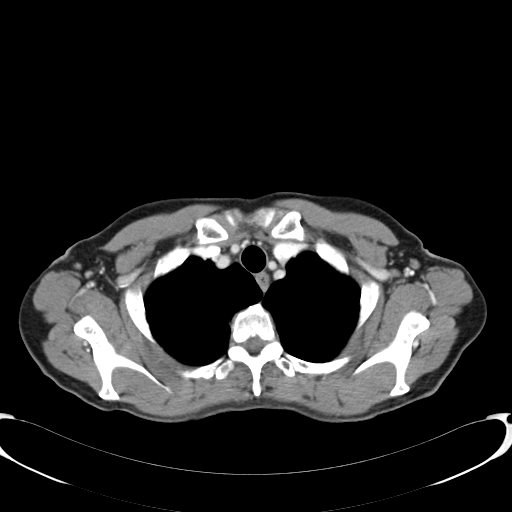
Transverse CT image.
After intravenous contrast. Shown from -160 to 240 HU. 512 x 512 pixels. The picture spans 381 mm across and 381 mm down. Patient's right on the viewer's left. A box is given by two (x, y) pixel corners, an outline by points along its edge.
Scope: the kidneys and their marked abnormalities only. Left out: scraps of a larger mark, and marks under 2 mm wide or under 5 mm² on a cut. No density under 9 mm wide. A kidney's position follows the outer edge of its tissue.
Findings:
The slice lies above the level of the kidneys, by roughly 25 cm; no kidney tissue is cut.